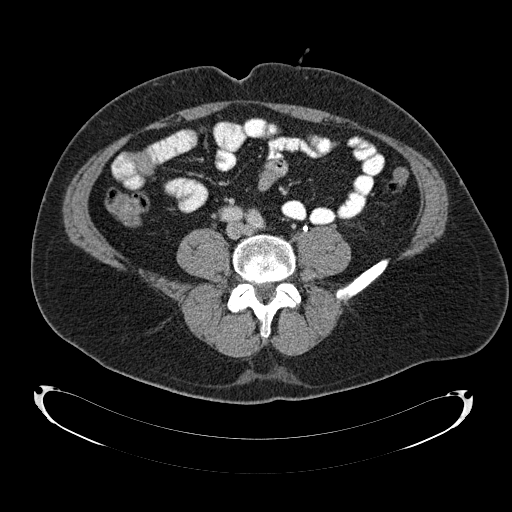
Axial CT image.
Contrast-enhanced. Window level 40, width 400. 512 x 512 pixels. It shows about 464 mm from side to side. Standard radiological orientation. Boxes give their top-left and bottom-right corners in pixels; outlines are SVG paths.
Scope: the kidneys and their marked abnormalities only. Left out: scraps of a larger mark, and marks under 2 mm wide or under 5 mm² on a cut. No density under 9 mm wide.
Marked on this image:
The slice lies below the level of the kidneys, by roughly 4 cm; no kidney tissue is cut.